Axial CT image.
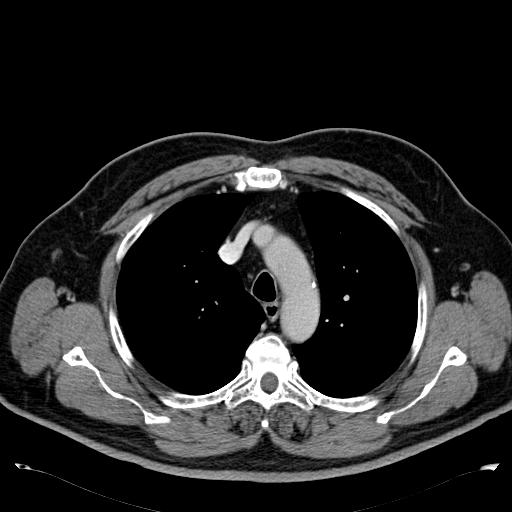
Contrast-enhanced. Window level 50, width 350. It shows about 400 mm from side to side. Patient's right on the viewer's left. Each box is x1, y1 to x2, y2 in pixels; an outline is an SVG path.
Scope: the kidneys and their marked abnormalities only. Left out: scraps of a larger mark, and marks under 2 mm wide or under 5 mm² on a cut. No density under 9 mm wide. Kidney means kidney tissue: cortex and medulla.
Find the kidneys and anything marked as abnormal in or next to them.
The slice lies above the level of the kidneys, by about 20 cm; no kidney tissue is cut.